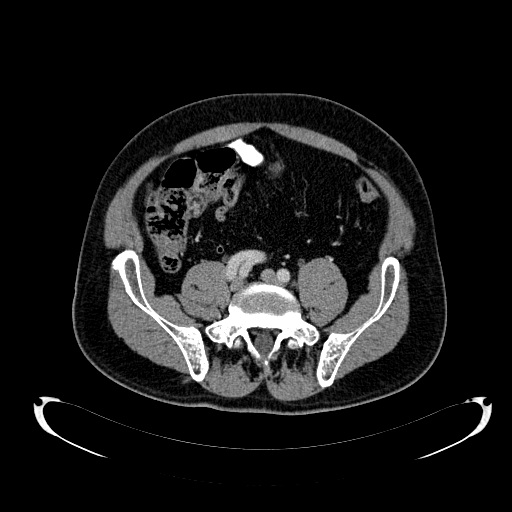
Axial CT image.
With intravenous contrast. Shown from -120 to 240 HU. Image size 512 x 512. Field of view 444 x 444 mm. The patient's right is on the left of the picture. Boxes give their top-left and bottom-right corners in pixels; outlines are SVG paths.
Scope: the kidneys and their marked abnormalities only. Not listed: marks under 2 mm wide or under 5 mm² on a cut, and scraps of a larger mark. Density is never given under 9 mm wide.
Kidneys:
No kidney is on this slice, which lies roughly 5 cm below the level of the kidneys.